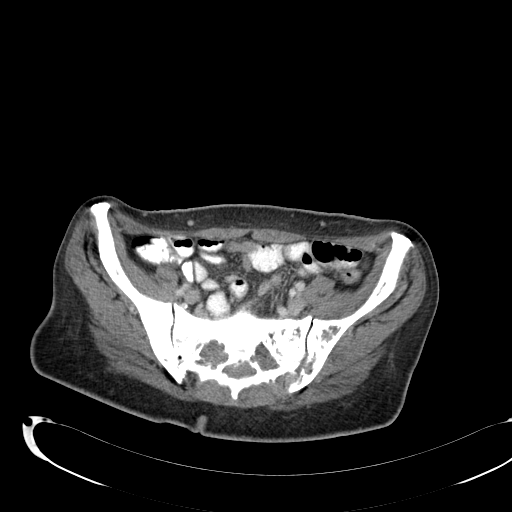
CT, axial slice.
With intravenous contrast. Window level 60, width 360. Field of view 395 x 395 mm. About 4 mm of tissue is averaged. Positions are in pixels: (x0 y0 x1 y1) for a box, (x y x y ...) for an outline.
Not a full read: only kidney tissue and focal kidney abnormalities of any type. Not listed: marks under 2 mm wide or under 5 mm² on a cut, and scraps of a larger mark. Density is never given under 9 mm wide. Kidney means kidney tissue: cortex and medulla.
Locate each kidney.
No kidney is on this slice, which lies about 6 cm below the level of the kidneys.
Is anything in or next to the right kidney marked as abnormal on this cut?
No.
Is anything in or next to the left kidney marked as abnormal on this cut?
No.